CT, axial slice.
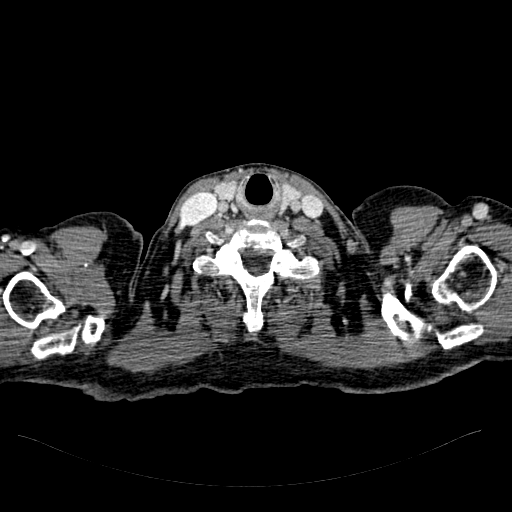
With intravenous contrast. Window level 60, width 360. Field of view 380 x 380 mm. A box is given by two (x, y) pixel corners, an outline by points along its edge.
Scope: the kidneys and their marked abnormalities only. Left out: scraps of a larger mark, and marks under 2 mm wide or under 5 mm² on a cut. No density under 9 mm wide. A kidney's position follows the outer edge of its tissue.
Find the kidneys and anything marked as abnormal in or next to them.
The slice lies above the level of the kidneys, by about 28 cm; no kidney tissue is cut.